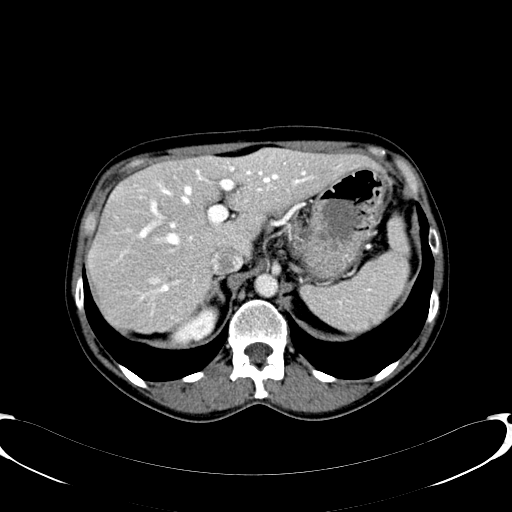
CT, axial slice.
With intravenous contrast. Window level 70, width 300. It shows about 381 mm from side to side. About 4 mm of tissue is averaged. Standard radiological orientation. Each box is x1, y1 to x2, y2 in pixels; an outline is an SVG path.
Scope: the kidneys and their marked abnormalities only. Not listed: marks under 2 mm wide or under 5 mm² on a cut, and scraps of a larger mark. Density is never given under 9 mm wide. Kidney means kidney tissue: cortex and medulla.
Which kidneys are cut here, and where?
Right kidney x1=169 y1=306 x2=219 y2=345; the slice crosses its upper pole. The left kidney is not seen on this cut.
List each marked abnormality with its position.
The right kidney shows no marked lesion here.